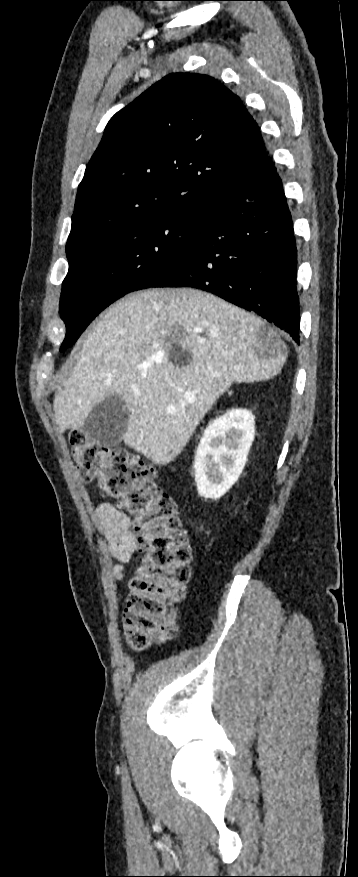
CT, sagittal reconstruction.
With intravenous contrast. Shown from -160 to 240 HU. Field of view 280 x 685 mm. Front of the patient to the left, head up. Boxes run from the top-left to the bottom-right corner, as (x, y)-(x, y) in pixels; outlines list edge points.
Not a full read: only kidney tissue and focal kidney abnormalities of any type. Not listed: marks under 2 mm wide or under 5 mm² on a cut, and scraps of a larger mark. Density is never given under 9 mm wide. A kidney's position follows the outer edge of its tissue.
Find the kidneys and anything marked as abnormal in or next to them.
Right kidney tissue: outline (231, 410) (248, 410) (251, 412) (254, 417) (254, 439) (251, 443) (250, 451) (246, 458) (245, 466) (239, 478) (227, 492) (217, 498) (208, 498) (203, 496) (199, 492) (198, 485) (196, 483) (196, 452) (200, 445) (200, 441) (204, 434) (204, 430) (214, 420) (218, 419) (219, 417).
The right kidney shows no marked focal abnormality here.